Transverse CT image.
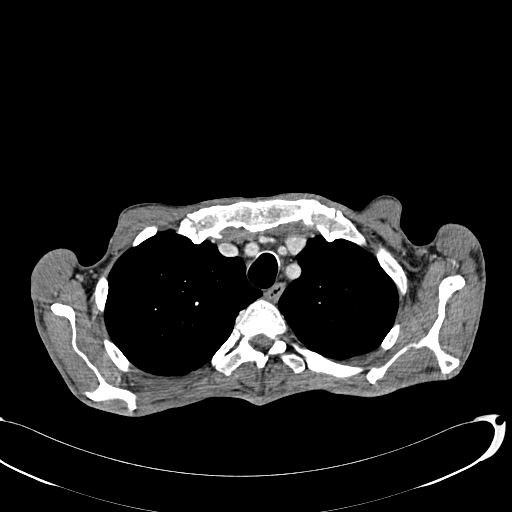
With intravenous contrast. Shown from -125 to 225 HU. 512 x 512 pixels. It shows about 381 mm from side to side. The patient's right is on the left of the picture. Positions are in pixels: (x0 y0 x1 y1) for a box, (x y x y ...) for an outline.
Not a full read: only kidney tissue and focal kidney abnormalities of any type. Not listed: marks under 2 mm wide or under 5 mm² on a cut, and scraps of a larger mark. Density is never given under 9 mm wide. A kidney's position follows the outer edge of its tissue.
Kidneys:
The slice lies above the level of the kidney, by roughly 28 cm; no kidney tissue is cut.